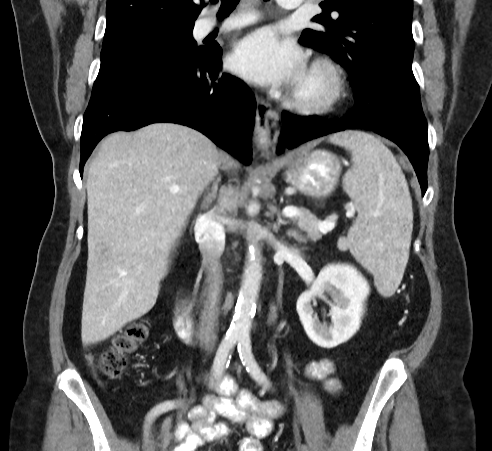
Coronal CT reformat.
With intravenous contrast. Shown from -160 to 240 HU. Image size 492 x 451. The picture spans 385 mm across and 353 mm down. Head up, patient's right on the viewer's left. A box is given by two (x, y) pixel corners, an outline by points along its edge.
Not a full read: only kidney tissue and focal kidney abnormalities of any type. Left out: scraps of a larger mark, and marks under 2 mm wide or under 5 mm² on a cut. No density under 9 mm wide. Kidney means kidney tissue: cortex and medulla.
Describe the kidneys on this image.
The right kidney is not seen on this cut. The left renal parenchyma is at (294, 261)-(371, 350).
No focal abnormality is marked in the left kidney on this image.